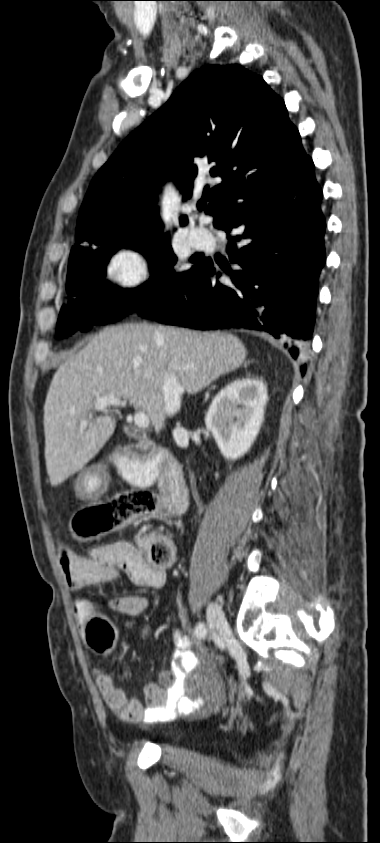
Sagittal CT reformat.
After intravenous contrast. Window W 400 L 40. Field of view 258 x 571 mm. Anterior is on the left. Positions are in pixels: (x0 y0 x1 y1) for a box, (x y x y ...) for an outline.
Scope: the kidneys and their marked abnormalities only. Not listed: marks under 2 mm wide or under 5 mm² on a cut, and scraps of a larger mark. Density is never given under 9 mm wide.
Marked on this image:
The right renal parenchyma is at (204 376 269 462).
The right kidney shows no marked focal abnormality here.